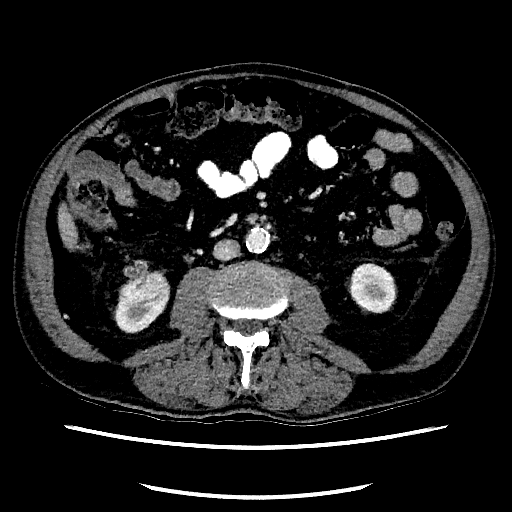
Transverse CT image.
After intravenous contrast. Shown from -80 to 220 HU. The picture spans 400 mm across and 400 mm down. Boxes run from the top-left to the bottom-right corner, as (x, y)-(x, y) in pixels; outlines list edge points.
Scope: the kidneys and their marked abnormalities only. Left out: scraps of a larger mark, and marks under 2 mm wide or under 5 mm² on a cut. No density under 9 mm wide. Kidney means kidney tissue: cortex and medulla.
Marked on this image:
Right kidney tissue: outline (145, 272) (158, 273) (164, 277) (165, 282) (168, 284) (169, 287) (168, 302) (166, 303) (163, 312) (145, 329) (141, 330) (140, 332) (134, 333) (124, 332) (118, 325) (118, 322) (116, 321) (116, 310) (118, 309) (120, 301) (120, 291) (125, 285) (131, 281) (132, 278) (138, 278); the slice crosses its lower third. Left kidney tissue: (347, 262)-(398, 314), at the level of its lower third.
Right renal lesion, at (126, 263)-(147, 279); seen only at its margin on this cut.
No lesion is recorded in the left kidney on this cut.